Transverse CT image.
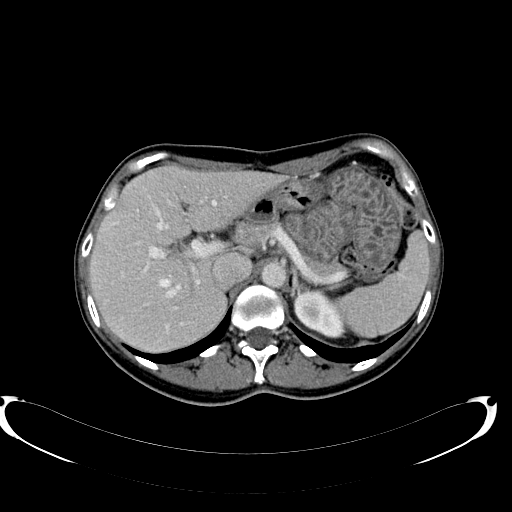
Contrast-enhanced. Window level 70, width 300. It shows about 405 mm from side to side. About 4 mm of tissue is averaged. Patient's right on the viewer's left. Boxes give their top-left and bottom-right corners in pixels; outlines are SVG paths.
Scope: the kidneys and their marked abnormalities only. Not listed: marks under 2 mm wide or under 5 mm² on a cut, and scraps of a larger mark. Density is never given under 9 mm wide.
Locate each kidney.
The right kidney is not seen on this cut. Left kidney tissue: x1=293 y1=290 x2=345 y2=338, cut through its upper third.
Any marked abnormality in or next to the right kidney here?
No.
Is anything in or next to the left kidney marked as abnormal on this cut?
No. No focal lesion is recorded in the left kidney on this cut.